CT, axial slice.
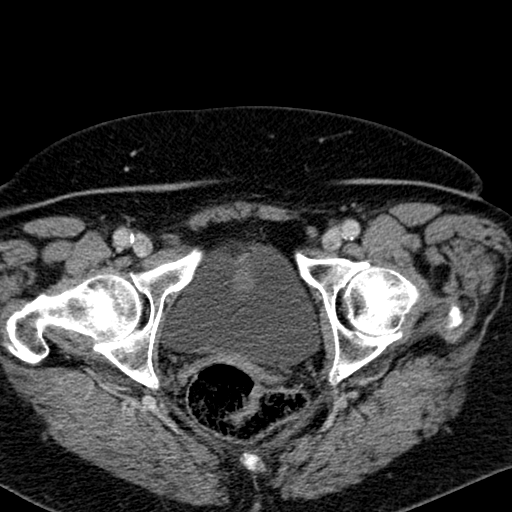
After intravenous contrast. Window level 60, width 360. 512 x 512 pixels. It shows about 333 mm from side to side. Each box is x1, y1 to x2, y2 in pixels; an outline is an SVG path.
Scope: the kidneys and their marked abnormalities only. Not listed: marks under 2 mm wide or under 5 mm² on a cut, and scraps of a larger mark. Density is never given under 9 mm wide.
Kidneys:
This slice is roughly 16 cm below the level of the kidneys and shows no kidney.